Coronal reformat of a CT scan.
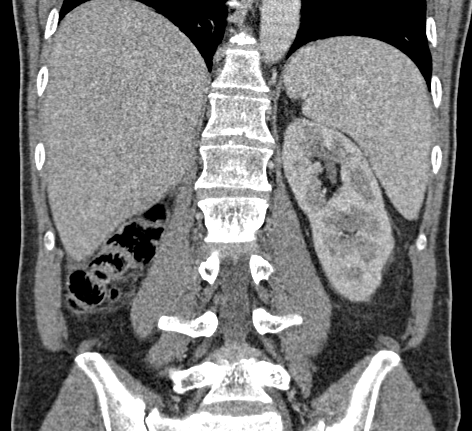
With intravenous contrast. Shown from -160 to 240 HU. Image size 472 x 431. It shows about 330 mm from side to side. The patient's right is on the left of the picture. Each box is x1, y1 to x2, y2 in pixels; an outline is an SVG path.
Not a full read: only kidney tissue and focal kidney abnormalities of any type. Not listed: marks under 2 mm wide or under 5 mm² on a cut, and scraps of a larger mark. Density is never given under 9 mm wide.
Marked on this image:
The right kidney is absent. The left renal parenchyma is at x1=281 y1=116 x2=396 y2=304.
No lesion is recorded in the left kidney on this cut.